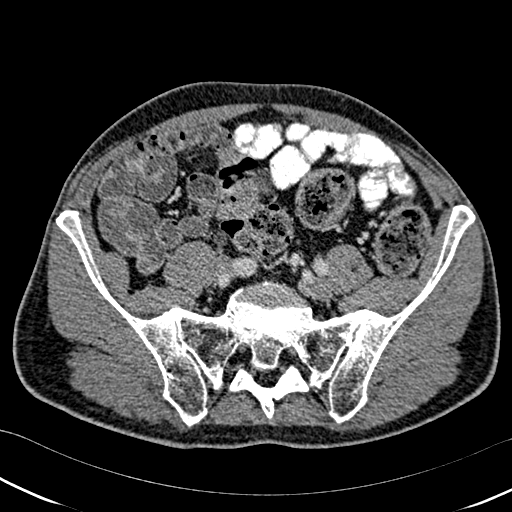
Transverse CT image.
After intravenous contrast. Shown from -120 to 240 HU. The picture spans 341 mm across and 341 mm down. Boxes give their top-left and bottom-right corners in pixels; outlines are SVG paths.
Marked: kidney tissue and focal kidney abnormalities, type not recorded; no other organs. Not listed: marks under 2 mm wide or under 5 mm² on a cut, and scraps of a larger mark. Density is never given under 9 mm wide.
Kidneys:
This slice is roughly 9 cm below the level of the kidneys and shows no kidney.